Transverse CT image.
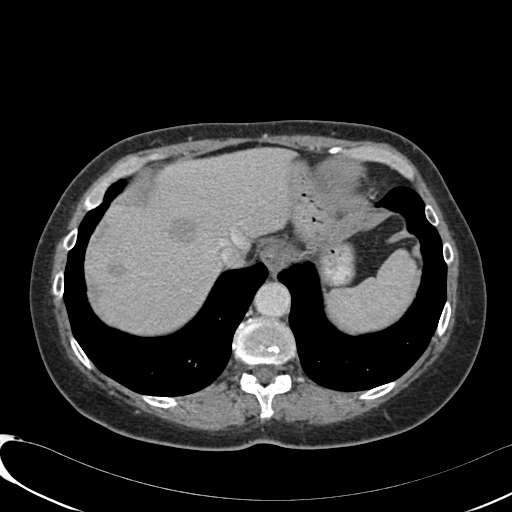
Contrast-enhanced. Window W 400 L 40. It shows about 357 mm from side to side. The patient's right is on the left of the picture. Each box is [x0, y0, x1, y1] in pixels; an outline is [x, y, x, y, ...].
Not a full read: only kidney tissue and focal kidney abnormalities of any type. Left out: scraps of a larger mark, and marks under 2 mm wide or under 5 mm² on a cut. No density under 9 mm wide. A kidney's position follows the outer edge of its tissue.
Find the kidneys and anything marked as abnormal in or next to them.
This slice is roughly 3 cm above the level of the kidneys and shows no kidney.